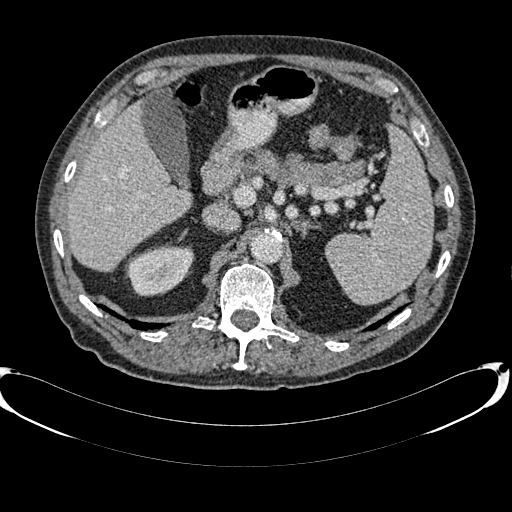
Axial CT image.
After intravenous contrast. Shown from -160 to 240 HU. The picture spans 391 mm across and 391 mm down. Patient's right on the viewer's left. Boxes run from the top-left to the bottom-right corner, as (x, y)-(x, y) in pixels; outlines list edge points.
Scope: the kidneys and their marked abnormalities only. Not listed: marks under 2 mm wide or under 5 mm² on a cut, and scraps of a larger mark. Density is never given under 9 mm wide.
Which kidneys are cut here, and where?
Right kidney (126, 245)-(194, 298); the slice crosses its upper third. The left kidney is not seen on this cut.
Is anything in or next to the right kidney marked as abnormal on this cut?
No. The right kidney shows no marked focal abnormality here.
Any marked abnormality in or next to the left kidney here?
No.